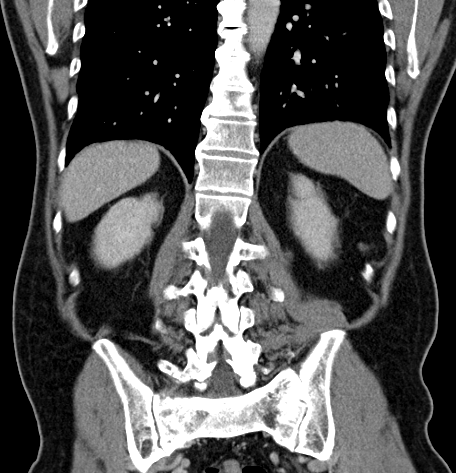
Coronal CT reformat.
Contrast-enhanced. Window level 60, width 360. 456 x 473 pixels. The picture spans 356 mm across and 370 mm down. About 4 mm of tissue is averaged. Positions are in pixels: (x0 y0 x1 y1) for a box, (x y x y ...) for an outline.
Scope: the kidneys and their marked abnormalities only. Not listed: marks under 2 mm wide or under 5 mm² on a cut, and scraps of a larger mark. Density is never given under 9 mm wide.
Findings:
Right kidney tissue: (92 195 160 267). Left kidney tissue: (289 174 341 265).
Left renal lesion, at (360 246 369 251); only its edge is cut here.
No focal abnormality is marked in the right kidney on this image.